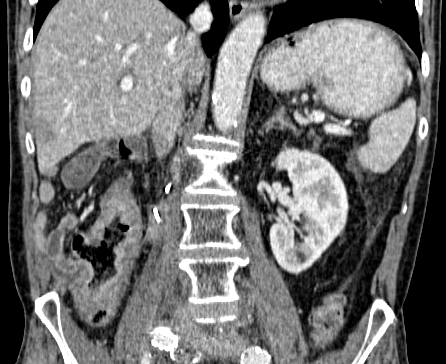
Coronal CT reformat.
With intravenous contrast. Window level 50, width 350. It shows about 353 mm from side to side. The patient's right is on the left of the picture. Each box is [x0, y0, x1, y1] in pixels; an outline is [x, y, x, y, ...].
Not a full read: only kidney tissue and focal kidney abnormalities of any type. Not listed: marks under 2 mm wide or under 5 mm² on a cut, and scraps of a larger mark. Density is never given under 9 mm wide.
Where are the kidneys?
The right kidney is not seen on this cut. The left renal parenchyma is at [268, 148, 350, 277].
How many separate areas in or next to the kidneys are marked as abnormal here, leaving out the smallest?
One.
- The left kidney has an abnormality of 14 x 9 mm, lower pole, at [294, 246, 309, 265]; average density -5 HU, lower than the kidney tissue beside it (about 135 HU).